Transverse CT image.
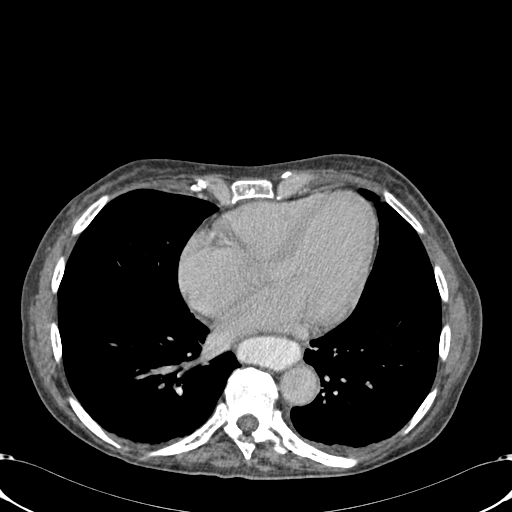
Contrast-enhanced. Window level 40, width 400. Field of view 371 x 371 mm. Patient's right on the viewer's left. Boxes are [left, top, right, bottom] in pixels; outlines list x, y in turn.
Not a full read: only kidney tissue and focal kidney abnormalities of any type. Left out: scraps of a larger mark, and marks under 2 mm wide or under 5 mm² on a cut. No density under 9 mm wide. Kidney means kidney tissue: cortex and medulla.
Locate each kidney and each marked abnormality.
The slice lies above the level of the kidneys, by about 13 cm; no kidney tissue is cut.